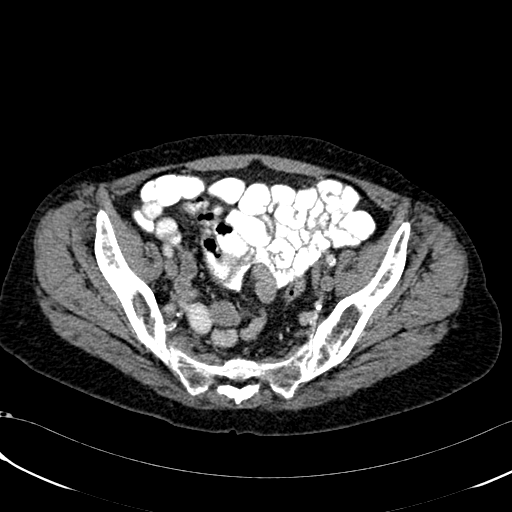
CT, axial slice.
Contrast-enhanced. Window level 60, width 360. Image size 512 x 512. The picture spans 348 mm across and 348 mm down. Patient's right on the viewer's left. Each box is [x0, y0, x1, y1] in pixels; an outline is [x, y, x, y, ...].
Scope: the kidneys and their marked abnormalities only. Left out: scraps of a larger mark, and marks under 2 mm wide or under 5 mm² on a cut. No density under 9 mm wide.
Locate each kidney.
No kidney is on this slice, which lies about 10 cm below the level of the kidneys.
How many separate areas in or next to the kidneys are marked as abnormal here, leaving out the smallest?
None.